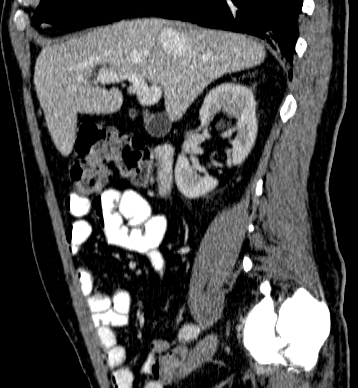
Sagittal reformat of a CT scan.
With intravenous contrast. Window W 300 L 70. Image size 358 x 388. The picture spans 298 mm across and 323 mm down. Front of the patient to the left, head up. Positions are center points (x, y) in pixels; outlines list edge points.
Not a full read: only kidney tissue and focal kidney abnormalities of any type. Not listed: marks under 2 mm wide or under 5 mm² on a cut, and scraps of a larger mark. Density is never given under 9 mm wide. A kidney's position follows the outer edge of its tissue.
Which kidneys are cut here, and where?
Right kidney tissue: in two parts, outline (181, 152) (188, 157) (189, 161) (201, 175) (208, 175) (216, 179) (217, 186) (208, 195) (205, 195) (203, 197) (186, 197) (182, 195) (178, 190) (175, 181) (175, 167) (178, 156) and outline (224, 83) (237, 83) (242, 86) (247, 86) (253, 92) (255, 99) (255, 114) (258, 124) (257, 139) (252, 149) (252, 152) (247, 159) (241, 164) (233, 163) (233, 157) (231, 154) (232, 146) (230, 144) (237, 132) (237, 122) (230, 117) (230, 115) (223, 109) (215, 114) (211, 123) (208, 125) (202, 125) (199, 120) (202, 104) (208, 93) (216, 86).
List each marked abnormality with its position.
No focal abnormality is marked in the right kidney on this image.